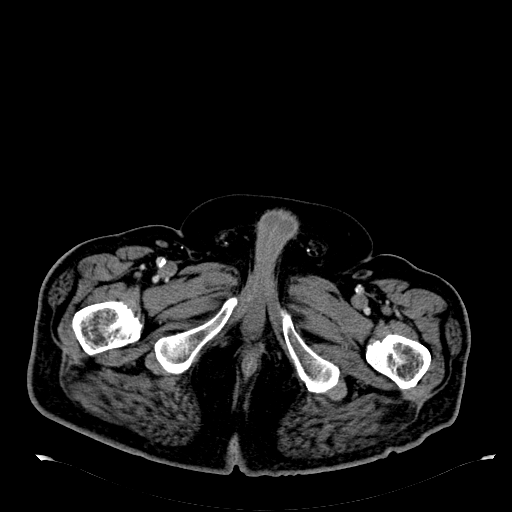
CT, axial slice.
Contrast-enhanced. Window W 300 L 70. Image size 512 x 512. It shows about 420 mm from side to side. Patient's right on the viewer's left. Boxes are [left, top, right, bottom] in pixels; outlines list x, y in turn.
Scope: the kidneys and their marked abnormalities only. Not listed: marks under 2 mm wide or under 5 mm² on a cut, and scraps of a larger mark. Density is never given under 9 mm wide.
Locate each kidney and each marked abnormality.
This slice is about 25 cm below the level of the kidneys and shows no kidney.